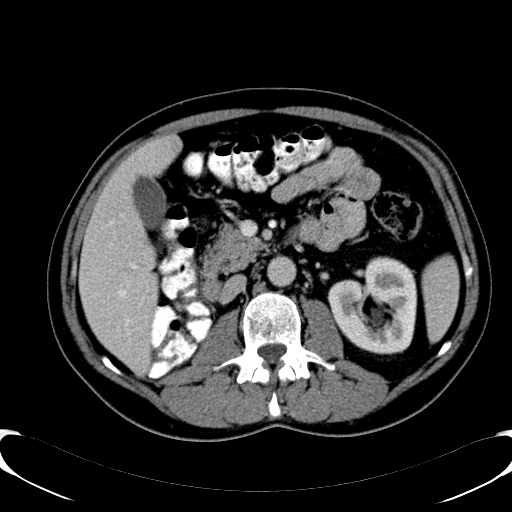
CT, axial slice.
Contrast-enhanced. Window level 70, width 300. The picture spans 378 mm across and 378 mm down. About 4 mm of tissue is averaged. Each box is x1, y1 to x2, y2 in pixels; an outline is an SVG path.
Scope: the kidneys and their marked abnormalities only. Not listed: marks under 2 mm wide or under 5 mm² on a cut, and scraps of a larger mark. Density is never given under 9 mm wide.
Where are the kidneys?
The right renal fossa holds no kidney. The left renal parenchyma is at x1=326 y1=255 x2=419 y2=356.
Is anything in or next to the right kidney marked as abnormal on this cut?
No.
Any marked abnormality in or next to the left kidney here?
No. No focal abnormality is marked in the left kidney on this image.